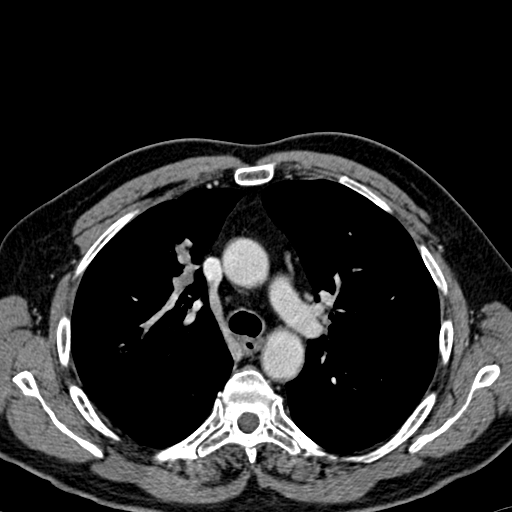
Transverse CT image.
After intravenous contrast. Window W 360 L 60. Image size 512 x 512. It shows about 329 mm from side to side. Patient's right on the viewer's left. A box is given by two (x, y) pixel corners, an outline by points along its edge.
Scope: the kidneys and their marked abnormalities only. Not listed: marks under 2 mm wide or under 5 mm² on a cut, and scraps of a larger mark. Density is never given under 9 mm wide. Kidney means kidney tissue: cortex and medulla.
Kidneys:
This slice is about 14 cm above the level of the kidneys and shows no kidney.